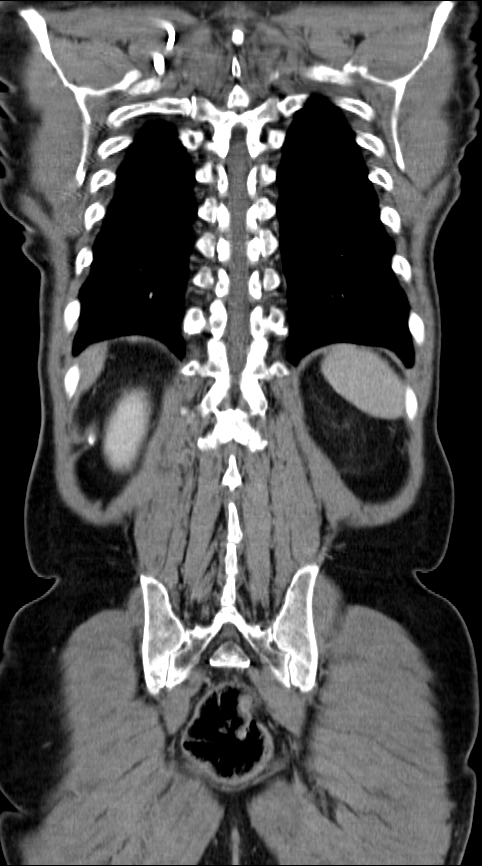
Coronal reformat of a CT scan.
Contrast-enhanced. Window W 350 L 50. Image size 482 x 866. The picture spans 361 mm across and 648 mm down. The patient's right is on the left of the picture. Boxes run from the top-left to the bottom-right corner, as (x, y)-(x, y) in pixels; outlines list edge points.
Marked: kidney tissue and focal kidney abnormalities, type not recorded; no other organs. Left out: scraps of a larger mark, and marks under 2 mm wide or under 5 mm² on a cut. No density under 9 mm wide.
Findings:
The right renal parenchyma is at (103, 391)-(152, 475). The left kidney is not seen on this cut.
No focal abnormality is recorded in the right kidney on this cut.